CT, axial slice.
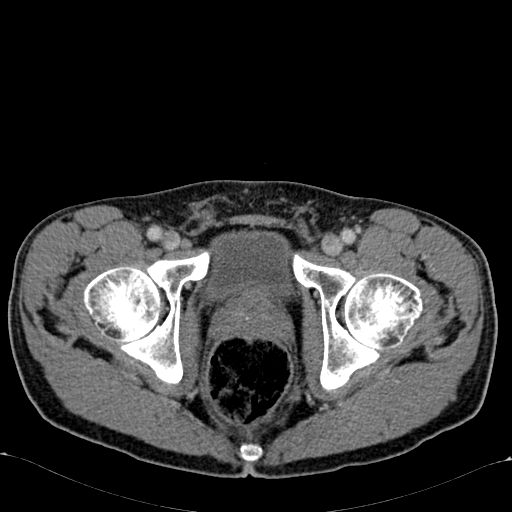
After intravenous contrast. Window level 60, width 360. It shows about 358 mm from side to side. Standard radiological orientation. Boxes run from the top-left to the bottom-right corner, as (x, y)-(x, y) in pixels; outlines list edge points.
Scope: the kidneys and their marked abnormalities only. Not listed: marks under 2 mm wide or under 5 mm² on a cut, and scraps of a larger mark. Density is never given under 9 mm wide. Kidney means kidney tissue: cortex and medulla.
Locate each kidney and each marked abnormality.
No kidney is on this slice, which lies roughly 18 cm below the level of the kidney.